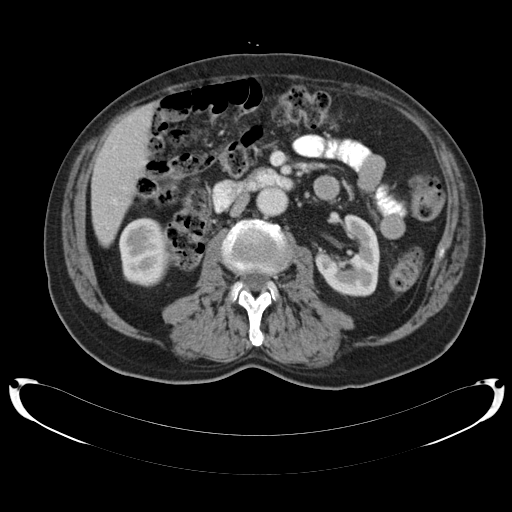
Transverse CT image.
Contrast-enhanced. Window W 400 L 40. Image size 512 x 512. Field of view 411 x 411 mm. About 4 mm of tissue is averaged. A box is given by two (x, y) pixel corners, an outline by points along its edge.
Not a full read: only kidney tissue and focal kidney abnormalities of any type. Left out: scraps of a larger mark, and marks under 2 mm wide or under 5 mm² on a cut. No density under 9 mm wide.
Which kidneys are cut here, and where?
Right kidney tissue: (117, 216)-(170, 287). Left kidney tissue: (314, 213)-(382, 298), at the level of its middle third.
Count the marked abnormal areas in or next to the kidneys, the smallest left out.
None.
No focal abnormality is marked in either kidney on this image.